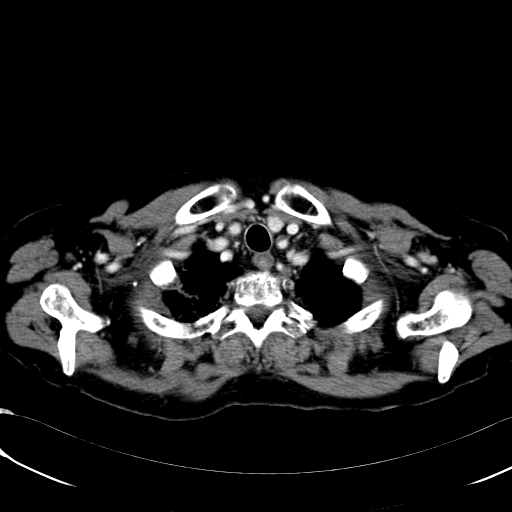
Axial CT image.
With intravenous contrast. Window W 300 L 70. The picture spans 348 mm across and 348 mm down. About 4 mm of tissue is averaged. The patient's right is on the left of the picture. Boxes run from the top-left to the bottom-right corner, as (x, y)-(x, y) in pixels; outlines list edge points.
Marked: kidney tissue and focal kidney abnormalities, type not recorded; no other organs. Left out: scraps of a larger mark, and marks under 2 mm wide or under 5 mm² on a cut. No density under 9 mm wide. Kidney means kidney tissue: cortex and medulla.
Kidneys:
No kidney is on this slice, which lies roughly 25 cm above the level of the kidneys.